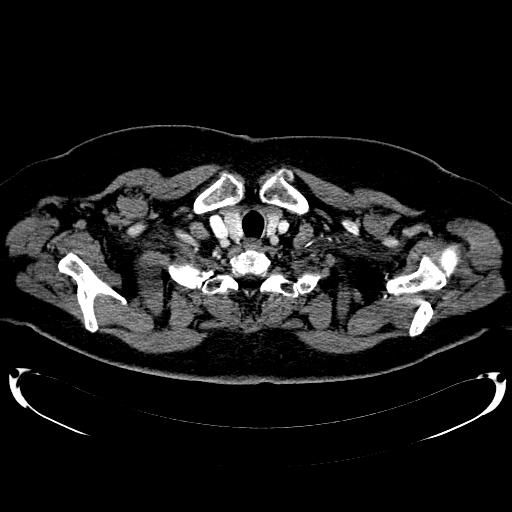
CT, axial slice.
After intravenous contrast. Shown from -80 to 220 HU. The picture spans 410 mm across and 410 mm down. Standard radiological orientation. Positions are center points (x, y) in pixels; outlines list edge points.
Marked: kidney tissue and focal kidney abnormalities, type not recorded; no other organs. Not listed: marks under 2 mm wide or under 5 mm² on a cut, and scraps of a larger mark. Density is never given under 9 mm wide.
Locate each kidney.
This slice is roughly 32 cm above the level of the kidney and shows no kidney.
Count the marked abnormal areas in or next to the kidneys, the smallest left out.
None.